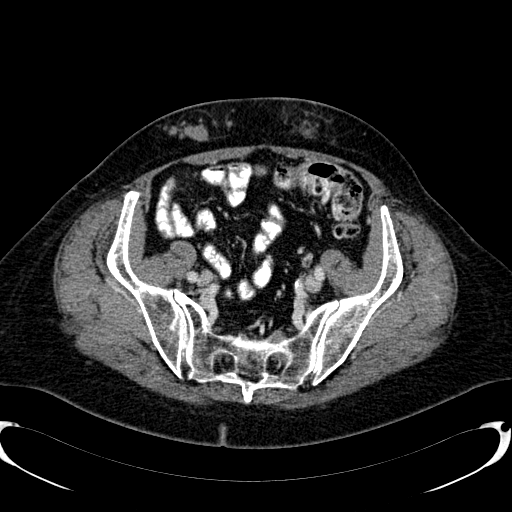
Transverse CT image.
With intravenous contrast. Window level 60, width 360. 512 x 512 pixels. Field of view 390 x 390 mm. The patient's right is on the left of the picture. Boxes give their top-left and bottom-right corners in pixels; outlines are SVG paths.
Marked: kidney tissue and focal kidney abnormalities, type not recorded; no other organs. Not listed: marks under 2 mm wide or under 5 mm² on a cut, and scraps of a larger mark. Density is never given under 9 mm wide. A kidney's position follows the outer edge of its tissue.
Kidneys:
No kidney is on this slice, which lies about 9 cm below the level of the kidney.